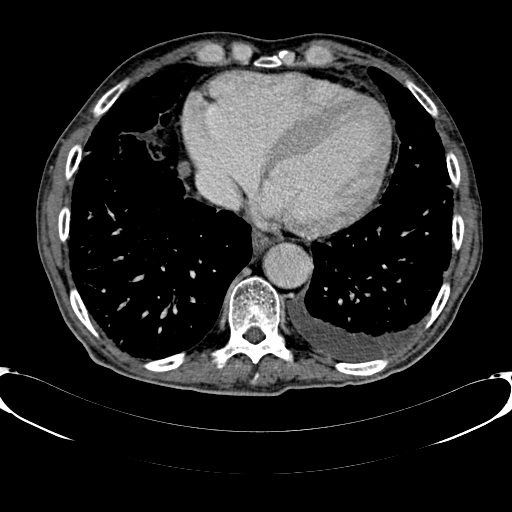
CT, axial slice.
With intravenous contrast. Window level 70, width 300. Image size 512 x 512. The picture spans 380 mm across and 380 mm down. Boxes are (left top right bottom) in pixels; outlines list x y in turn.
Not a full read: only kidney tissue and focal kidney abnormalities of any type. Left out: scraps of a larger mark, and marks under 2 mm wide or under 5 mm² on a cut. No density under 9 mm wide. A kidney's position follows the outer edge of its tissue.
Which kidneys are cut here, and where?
This slice is roughly 5 cm above the level of the kidneys and shows no kidney.
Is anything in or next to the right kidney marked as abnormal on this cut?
No.
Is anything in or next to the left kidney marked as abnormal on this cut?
No.